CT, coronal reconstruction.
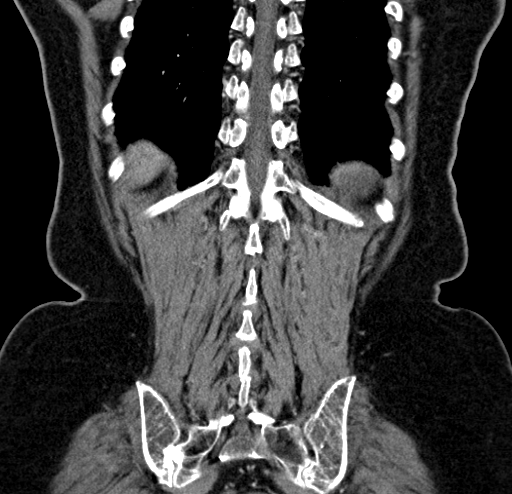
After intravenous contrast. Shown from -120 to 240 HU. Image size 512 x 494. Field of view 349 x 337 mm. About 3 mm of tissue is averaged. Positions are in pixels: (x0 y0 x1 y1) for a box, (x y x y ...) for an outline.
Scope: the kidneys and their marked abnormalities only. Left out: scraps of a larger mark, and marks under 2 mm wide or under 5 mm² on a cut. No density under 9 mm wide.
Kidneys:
No right kidney on this image. On the left, this cut meets only the lesion; it joins the kidney tissue on other slices.
- Lesion of the left kidney, 26 x 19 mm, at (337 170 377 200); about 10 HU inside.